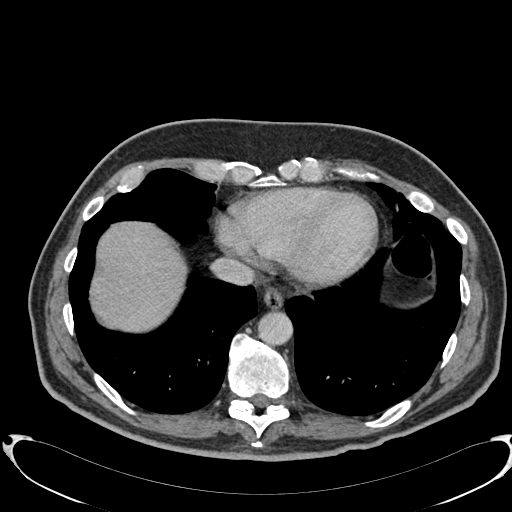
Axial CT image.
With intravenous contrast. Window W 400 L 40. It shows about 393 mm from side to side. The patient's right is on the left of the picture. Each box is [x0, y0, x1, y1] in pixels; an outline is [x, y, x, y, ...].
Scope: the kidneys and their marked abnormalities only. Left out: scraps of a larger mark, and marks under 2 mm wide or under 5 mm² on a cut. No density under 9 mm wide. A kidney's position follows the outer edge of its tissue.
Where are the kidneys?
No kidney is on this slice, which lies roughly 8 cm above the level of the kidneys.
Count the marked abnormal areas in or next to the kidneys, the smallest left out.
None.